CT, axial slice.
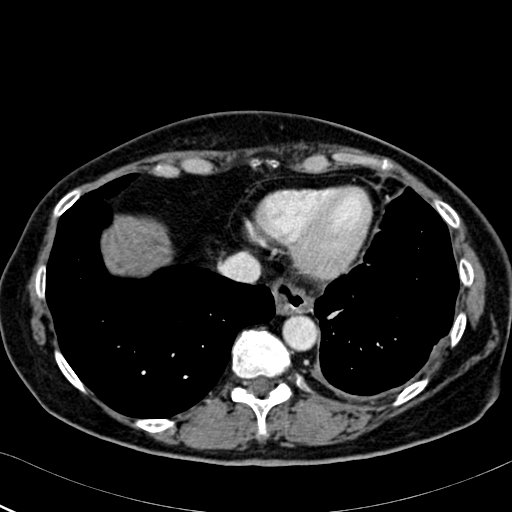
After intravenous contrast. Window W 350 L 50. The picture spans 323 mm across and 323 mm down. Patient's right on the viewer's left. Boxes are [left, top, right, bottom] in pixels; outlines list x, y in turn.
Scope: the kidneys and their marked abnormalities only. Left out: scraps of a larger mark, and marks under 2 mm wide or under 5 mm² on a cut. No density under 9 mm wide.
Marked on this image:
No kidney is on this slice, which lies roughly 6 cm above the level of the kidneys.